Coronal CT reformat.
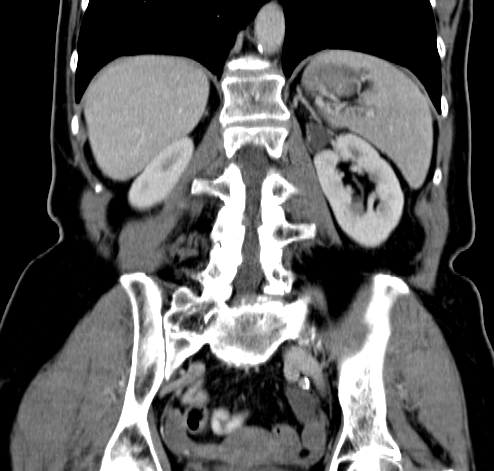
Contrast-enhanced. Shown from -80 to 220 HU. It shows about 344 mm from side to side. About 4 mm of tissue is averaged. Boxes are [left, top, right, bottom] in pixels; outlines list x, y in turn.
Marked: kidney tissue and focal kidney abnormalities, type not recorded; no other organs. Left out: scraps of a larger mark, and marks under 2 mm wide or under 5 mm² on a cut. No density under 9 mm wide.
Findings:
The right renal parenchyma is at [127, 134, 196, 211]. Left kidney [313, 131, 405, 249].
No focal lesion is recorded in either kidney on this cut.